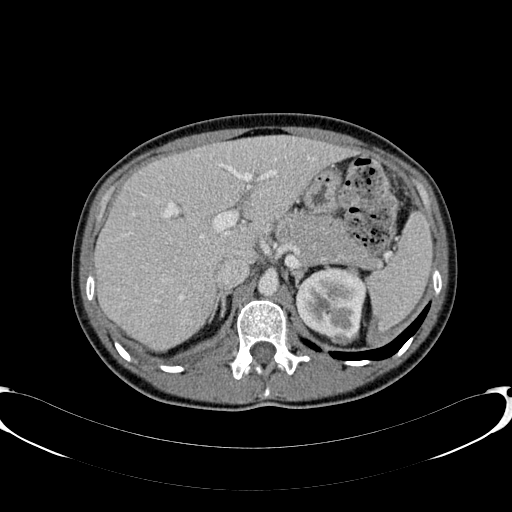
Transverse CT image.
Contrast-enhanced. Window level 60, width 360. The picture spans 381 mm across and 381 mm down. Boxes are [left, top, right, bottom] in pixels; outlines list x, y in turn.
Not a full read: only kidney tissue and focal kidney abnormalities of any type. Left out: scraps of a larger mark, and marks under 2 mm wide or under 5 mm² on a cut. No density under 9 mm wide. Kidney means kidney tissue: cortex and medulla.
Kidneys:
The right kidney is not seen on this cut. Left kidney [294, 267, 366, 340].
Abnormality of the left kidney, 2.2 x 0.8 cm, at [329, 333, 360, 346]. 3.0 x 1.8 cm abnormality of the left kidney, posterolateral part, outline [372, 321, 378, 323, 378, 327, 382, 331, 383, 331, 397, 323, 402, 323, 402, 325, 400, 325, 399, 325, 401, 326, 391, 337, 389, 337, 383, 343, 376, 346, 369, 346, 366, 342, 366, 329]; on this cut it lies apart from the kidney tissue, which it reaches on other slices; mean about 65 HU.
Summary: two separate marked areas; the largest, on the left, measures 3.0 x 1.8 cm.